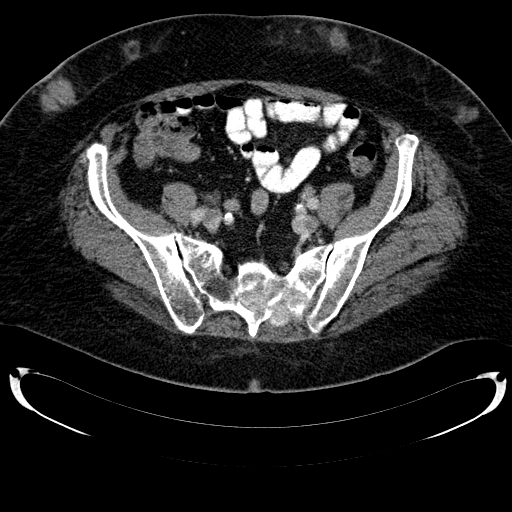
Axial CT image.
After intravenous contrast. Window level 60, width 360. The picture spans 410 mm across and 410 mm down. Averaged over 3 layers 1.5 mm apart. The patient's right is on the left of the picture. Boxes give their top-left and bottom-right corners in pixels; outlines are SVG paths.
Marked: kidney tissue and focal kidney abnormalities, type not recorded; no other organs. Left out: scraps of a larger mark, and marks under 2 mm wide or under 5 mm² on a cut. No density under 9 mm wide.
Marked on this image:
The slice lies below the level of the kidney, by roughly 6 cm; no kidney tissue is cut.